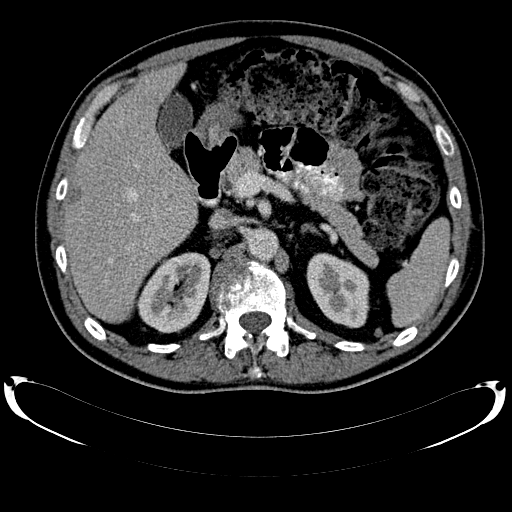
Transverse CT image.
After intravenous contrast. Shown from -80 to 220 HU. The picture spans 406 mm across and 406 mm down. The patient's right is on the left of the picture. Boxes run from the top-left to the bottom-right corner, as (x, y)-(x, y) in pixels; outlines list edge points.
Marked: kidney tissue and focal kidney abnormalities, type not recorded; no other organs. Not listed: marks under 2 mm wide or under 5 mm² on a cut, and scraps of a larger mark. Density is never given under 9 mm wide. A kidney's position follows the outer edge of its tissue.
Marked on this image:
Right kidney tissue: outline (186, 253) (201, 254) (205, 256) (209, 261) (210, 279) (206, 298) (197, 318) (192, 324) (180, 331) (173, 333) (157, 332) (158, 331) (149, 326) (141, 316) (140, 297) (149, 279) (164, 262) (171, 258). Left kidney tissue: outline (319, 253) (328, 253) (330, 255) (349, 262) (361, 269) (367, 275) (368, 316) (362, 326) (355, 328) (336, 323) (334, 320) (324, 313) (315, 299) (308, 283) (308, 267) (312, 257), cut through its upper third.
No focal lesion is recorded in either kidney on this cut.